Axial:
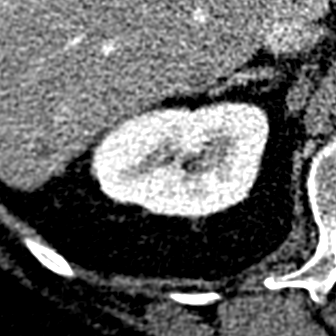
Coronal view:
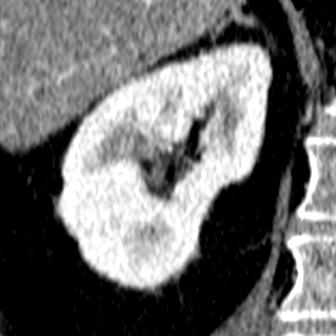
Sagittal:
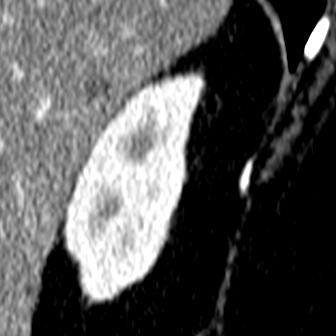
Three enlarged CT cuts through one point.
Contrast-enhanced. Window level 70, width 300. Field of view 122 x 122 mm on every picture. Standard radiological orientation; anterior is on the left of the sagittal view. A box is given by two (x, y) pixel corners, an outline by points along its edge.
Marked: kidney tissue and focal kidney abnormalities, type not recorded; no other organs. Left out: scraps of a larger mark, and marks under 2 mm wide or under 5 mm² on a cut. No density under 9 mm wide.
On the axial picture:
The right renal parenchyma is at (90, 100)-(272, 218).
No lesion is recorded in the right kidney on this cut.
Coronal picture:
Right kidney (54, 45)-(274, 293).
The right kidney shows no marked lesion here.
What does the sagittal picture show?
Right kidney (62, 74)-(205, 302).
The right kidney shows no marked lesion here.